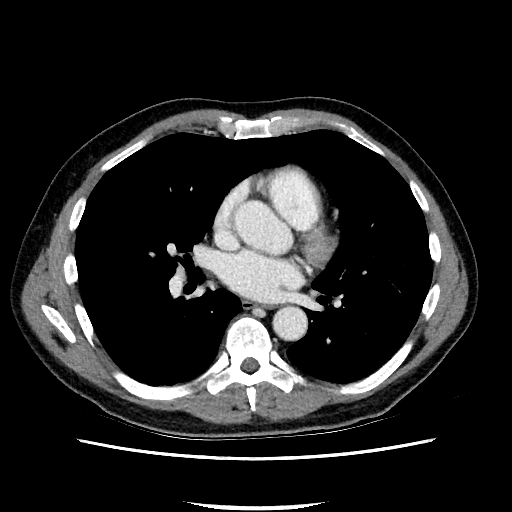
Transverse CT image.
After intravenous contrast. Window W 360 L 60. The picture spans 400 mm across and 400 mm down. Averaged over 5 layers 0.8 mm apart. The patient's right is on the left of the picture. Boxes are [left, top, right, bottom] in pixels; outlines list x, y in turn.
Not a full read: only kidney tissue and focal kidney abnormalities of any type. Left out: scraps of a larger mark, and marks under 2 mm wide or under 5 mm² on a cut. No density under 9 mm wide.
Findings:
This slice is roughly 12 cm above the level of the kidneys and shows no kidney.